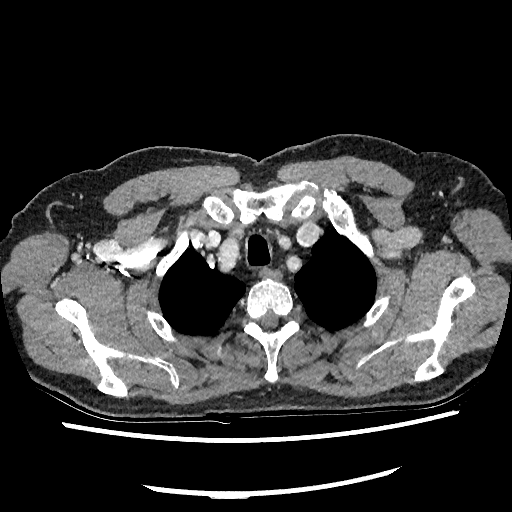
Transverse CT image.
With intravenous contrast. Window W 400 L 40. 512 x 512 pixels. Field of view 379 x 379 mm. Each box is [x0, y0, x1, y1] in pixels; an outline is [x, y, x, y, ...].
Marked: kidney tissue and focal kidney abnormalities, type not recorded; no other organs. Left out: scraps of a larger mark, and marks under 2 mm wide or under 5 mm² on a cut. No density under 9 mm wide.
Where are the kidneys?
This slice is about 26 cm above the level of the kidneys and shows no kidney.
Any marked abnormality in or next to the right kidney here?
No.
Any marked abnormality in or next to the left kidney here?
No.